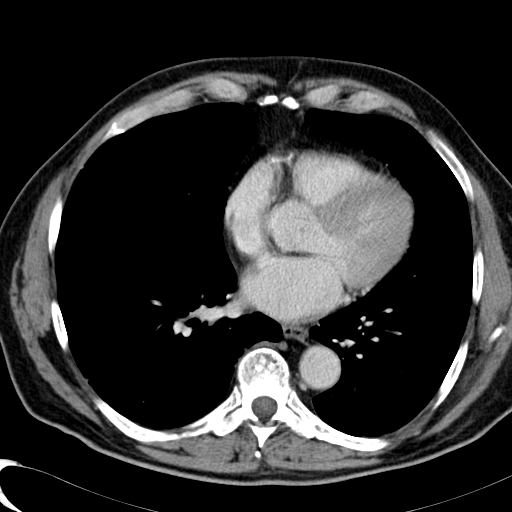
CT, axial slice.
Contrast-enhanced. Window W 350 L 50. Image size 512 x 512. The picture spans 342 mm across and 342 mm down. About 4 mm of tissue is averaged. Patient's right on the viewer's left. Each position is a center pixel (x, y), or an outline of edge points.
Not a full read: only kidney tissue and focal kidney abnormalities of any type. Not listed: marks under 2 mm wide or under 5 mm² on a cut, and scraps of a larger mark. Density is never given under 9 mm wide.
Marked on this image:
No kidney is on this slice, which lies about 10 cm above the level of the kidneys.